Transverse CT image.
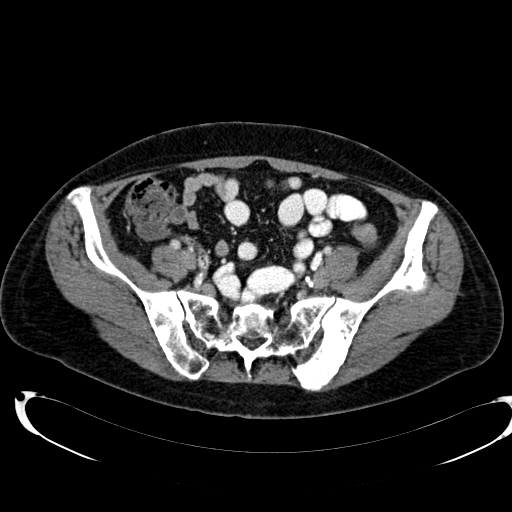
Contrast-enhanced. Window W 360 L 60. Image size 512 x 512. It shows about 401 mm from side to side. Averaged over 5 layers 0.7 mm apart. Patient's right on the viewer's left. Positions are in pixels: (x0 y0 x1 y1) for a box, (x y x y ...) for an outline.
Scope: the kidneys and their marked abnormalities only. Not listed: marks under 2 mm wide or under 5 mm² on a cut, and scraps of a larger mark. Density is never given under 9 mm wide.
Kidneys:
This slice is about 5 cm below the level of the kidneys and shows no kidney.